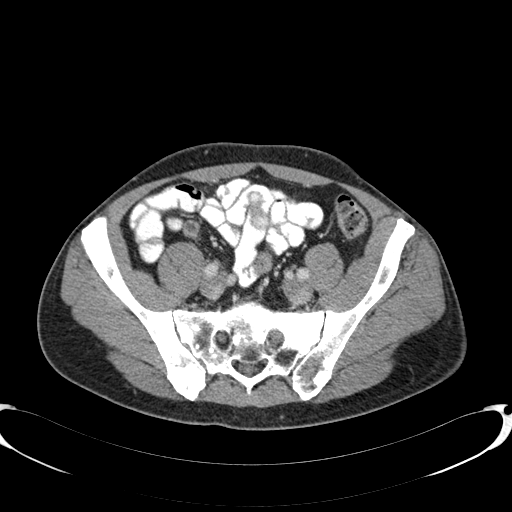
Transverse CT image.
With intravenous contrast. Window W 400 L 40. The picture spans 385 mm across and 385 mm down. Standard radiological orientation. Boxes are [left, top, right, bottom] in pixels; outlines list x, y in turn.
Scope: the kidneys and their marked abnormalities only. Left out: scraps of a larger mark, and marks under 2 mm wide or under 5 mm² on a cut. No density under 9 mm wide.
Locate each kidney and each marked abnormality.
The slice lies below the level of the kidneys, by roughly 7 cm; no kidney tissue is cut.